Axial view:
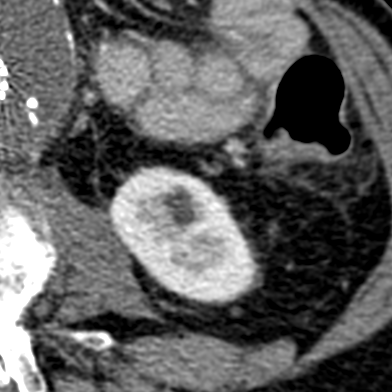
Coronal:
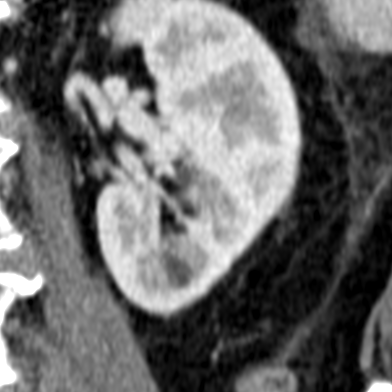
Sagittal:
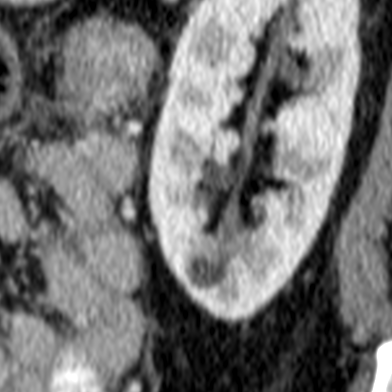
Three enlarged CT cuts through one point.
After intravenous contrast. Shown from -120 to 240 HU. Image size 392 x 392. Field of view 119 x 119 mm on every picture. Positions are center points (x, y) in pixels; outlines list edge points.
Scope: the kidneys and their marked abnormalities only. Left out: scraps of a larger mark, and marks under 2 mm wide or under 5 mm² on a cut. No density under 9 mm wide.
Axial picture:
Left kidney tissue: outline (140, 169) (169, 169) (175, 172) (183, 172) (186, 177) (193, 177) (203, 184) (209, 185) (210, 189) (216, 195) (219, 195) (226, 205) (230, 206) (230, 214) (235, 219) (238, 227) (246, 235) (251, 253) (256, 256) (256, 266) (259, 269) (256, 275) (256, 283) (252, 284) (245, 294) (234, 297) (231, 302) (195, 302) (192, 297) (176, 294) (168, 286) (152, 277) (144, 262) (131, 251) (131, 246) (124, 242) (123, 235) (118, 230) (118, 223) (113, 220) (113, 212) (111, 210) (113, 206) (113, 196) (118, 193) (123, 181) (130, 179) (134, 172), cut through its lower pole.
The left kidney has a focal abnormality of 1.3 x 1.0 cm, anterior part, outline (179, 187) (182, 187) (191, 196) (196, 206) (196, 220) (193, 224) (188, 226) (185, 229) (182, 229) (173, 220) (173, 218) (170, 215) (170, 210) (168, 207) (160, 202) (160, 198) (163, 195) (166, 195) (169, 192) (176, 190); mean about 10 HU, near water density.
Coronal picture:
Left kidney tissue: outline (125, 0) (204, 0) (226, 6) (245, 18) (269, 42) (277, 60) (284, 67) (287, 79) (291, 83) (296, 97) (300, 128) (300, 148) (298, 174) (291, 197) (285, 203) (284, 208) (260, 232) (258, 237) (250, 244) (242, 257) (234, 263) (225, 276) (216, 281) (198, 300) (173, 317) (159, 317) (151, 314) (145, 309) (139, 308) (131, 299) (127, 298) (119, 283) (113, 277) (112, 271) (103, 257) (100, 248) (100, 226) (97, 207) (101, 193) (107, 187) (137, 182) (158, 185) (163, 195) (163, 204) (159, 212) (160, 227) (165, 234) (176, 235) (182, 232) (183, 221) (192, 212) (186, 203) (187, 197) (201, 183) (201, 173) (198, 169) (188, 166) (175, 150) (172, 127) (160, 113) (158, 88) (152, 79) (144, 49) (134, 42) (119, 41) (111, 31) (113, 15) (120, 9) (121, 4).
- 1.4 x 0.9 cm focal abnormality of the left kidney, lower pole, outline (170, 245) (177, 246) (174, 251) (174, 252) (185, 263) (193, 265) (195, 269) (194, 277) (191, 282) (185, 288) (182, 289) (176, 288) (169, 282) (167, 271) (163, 267) (162, 263) (163, 251).
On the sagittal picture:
Left kidney tissue: outline (205, 0) (359, 0) (359, 75) (354, 96) (354, 119) (351, 125) (351, 134) (346, 139) (341, 173) (333, 188) (328, 213) (321, 222) (316, 237) (306, 251) (304, 258) (297, 264) (292, 276) (269, 300) (264, 308) (236, 327) (219, 319) (209, 317) (204, 309) (193, 302) (177, 277) (172, 273) (169, 262) (161, 249) (153, 213) (153, 204) (149, 196) (151, 156) (156, 147) (156, 132) (161, 113) (166, 105) (169, 77) (172, 62) (177, 53) (177, 43) (185, 24) (190, 19) (195, 8) (partly outside the picture).
- 1.4 x 1.0 cm focal abnormality of the left kidney, anterior lower pole, at center (209, 270).
The focal abnormality at center (178, 208) (axial), center (178, 267) (coronal) and center (209, 270) (sagittal) is one and the same: left kidney, anterior lower pole, 11 mm wide, 13 mm deep and 13 mm tall on these cuts.